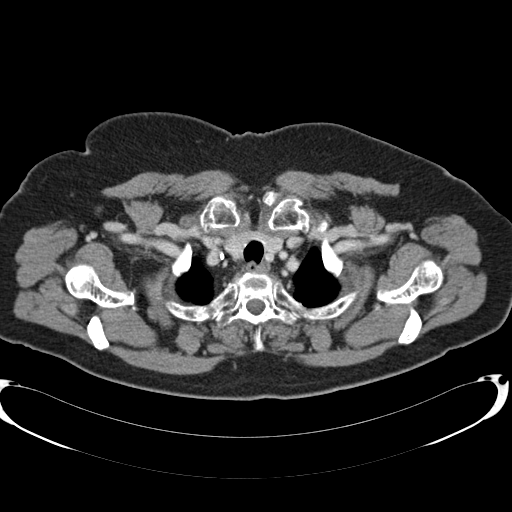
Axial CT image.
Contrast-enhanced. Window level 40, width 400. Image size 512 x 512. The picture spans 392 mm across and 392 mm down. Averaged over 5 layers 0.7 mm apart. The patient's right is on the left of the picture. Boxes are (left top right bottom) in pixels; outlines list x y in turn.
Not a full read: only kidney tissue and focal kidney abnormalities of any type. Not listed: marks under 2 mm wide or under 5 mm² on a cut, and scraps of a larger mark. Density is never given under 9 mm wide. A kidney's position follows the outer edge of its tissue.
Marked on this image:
No kidney is on this slice, which lies roughly 21 cm above the level of the kidneys.